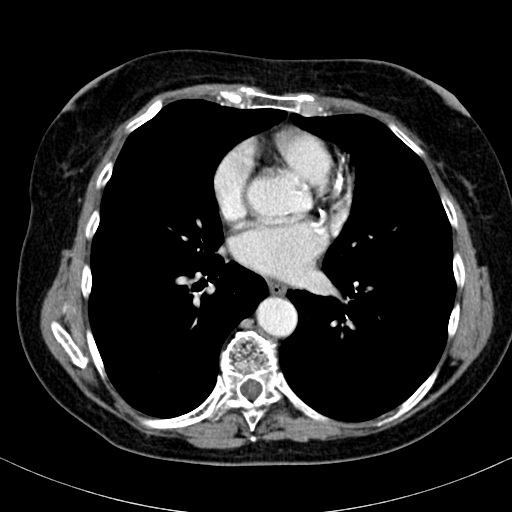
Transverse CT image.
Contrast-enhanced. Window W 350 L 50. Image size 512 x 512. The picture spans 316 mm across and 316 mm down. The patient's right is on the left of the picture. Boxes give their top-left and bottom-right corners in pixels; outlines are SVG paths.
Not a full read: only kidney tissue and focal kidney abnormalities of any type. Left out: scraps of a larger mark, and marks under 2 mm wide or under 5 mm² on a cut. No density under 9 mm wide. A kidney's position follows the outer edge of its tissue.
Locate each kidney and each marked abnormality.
No kidney is on this slice, which lies roughly 6 cm above the level of the kidneys.